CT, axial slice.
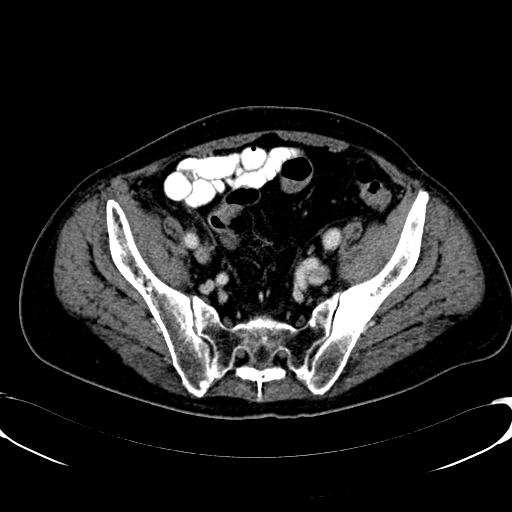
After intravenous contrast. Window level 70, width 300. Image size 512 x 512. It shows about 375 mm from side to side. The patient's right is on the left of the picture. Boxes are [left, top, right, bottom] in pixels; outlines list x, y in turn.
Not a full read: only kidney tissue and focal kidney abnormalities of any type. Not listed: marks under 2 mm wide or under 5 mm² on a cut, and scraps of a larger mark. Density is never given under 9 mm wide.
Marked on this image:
The slice lies below the level of the kidneys, by roughly 11 cm; no kidney tissue is cut.